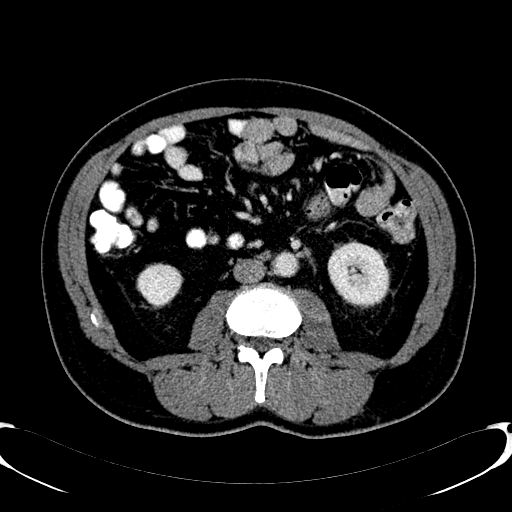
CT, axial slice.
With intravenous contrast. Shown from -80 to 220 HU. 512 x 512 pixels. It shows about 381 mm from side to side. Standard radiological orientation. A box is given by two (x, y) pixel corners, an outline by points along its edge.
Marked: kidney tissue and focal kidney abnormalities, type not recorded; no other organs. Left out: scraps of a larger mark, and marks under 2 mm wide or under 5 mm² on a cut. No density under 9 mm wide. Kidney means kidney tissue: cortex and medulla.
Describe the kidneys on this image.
Right kidney tissue: outline (159, 263) (162, 265) (168, 265) (173, 267) (174, 269) (179, 271) (181, 277) (183, 278) (179, 292) (167, 305) (163, 306) (153, 305) (151, 302) (146, 300) (140, 289) (140, 275) (148, 267) (158, 265), at the level of its lower third. Left kidney tissue: outline (348, 243) (360, 243) (361, 245) (371, 247) (382, 258) (384, 266) (386, 267) (389, 274) (390, 283) (389, 291) (382, 301) (367, 305) (353, 304) (352, 302) (345, 300) (337, 292) (331, 280) (331, 276) (329, 275) (328, 263) (333, 251) (341, 246) (347, 245), at the level of its lower third.
No focal abnormality is marked in either kidney on this image.